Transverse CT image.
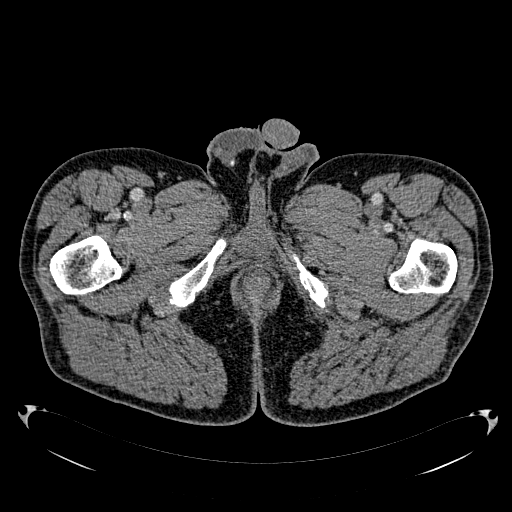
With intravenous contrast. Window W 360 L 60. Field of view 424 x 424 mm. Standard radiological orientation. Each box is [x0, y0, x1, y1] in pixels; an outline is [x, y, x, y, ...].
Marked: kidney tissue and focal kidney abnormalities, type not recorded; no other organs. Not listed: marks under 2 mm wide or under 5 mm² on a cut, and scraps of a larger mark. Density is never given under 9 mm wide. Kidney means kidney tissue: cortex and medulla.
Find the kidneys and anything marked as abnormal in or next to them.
The slice lies below the level of the kidney, by roughly 25 cm; no kidney tissue is cut.